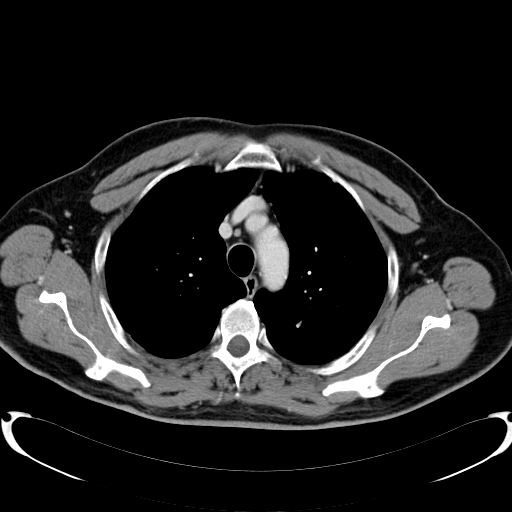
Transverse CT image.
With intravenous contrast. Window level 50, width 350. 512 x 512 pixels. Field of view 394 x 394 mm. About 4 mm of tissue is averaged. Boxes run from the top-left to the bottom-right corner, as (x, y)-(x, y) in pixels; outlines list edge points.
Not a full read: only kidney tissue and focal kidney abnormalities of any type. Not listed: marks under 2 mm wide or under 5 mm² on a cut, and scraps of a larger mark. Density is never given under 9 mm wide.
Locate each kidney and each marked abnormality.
The slice lies above the level of the kidneys, by roughly 20 cm; no kidney tissue is cut.